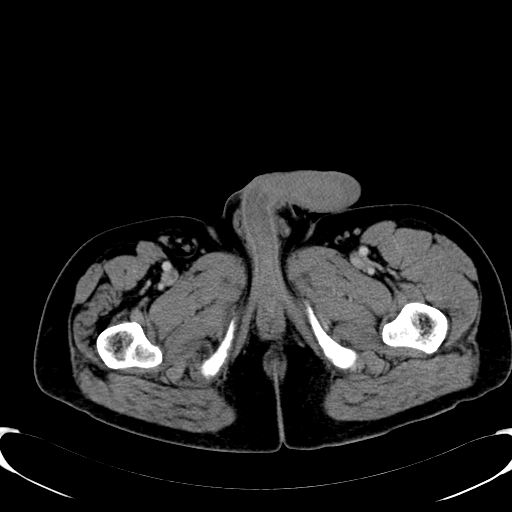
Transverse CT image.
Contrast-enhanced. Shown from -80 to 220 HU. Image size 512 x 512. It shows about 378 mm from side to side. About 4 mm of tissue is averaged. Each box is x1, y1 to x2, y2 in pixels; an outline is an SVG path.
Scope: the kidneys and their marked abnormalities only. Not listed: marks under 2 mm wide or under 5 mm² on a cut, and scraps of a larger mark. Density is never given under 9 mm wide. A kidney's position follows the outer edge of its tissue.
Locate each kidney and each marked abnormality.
The slice lies below the level of the kidney, by roughly 21 cm; no kidney tissue is cut.